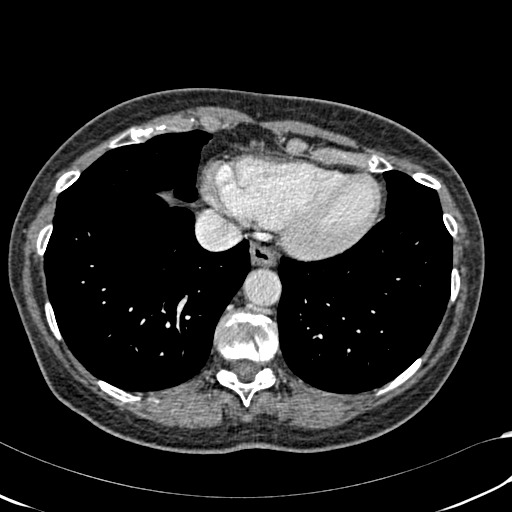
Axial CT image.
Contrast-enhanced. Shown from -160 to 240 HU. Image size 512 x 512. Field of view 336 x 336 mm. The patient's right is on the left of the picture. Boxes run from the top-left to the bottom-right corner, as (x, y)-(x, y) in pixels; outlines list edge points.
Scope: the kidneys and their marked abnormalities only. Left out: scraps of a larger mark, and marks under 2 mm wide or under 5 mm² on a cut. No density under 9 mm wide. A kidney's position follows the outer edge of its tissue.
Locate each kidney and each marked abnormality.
No kidney is on this slice, which lies about 6 cm above the level of the kidneys.